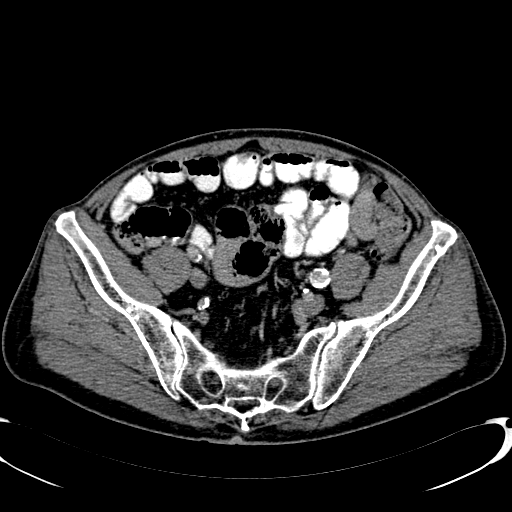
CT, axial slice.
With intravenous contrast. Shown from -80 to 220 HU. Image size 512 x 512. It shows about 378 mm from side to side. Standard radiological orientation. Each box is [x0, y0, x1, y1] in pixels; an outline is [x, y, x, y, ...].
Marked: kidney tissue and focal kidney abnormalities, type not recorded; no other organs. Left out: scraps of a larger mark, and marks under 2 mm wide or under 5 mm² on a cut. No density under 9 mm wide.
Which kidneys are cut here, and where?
This slice is about 6 cm below the level of the kidneys and shows no kidney.
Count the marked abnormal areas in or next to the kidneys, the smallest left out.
None.